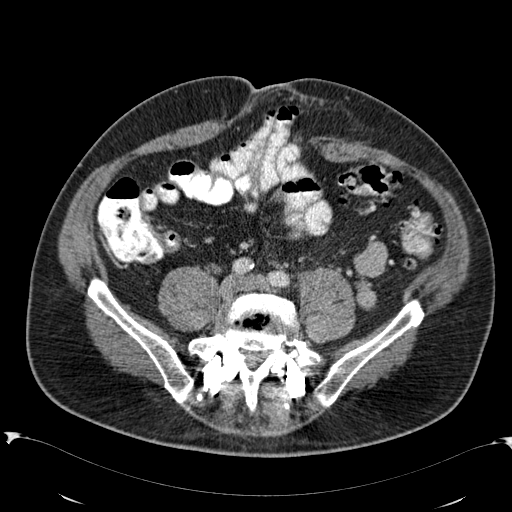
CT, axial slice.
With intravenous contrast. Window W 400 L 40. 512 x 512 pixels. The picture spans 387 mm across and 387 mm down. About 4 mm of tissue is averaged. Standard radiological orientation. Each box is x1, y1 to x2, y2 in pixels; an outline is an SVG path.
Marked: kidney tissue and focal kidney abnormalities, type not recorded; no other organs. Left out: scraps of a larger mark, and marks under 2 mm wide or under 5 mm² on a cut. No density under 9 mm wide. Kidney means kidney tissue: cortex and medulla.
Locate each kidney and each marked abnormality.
The slice lies below the level of the kidneys, by roughly 6 cm; no kidney tissue is cut.